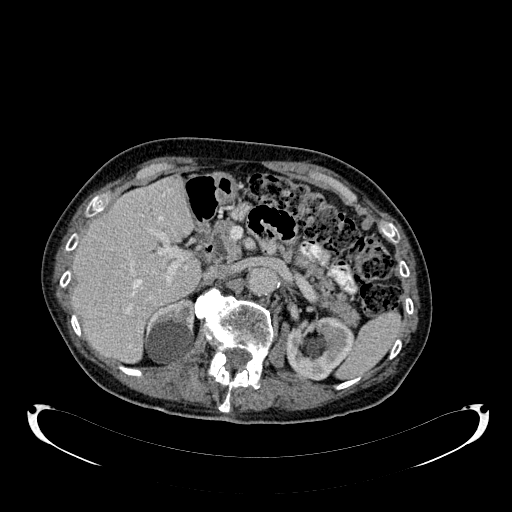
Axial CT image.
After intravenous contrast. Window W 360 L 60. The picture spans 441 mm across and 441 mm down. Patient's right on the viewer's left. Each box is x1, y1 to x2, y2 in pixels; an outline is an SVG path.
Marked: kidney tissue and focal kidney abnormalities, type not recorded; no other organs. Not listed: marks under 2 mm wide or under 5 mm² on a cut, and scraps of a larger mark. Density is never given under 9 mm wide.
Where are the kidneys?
Right kidney tissue: outline M181 301H189L192 302L195 305L193 331L188 328L187 325L184 322L176 321L172 317L157 322L151 329L149 335L146 336L150 319L154 313L160 309L165 308L167 305L178 303Z; the slice crosses its upper pole. The left renal parenchyma is at x1=285 y1=316 x2=356 y2=382.
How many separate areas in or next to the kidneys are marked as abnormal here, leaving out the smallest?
One.
Lesion of the right kidney, posterior part, 4.4 x 3.8 cm, outline M173 317L177 321L185 322L188 327L194 332V350L179 361H174L168 365H160L158 363L153 362L150 359L148 350L145 346V340L151 328L156 322Z; mean about 5 HU, close to water in density.
The left kidney shows no marked lesion here.